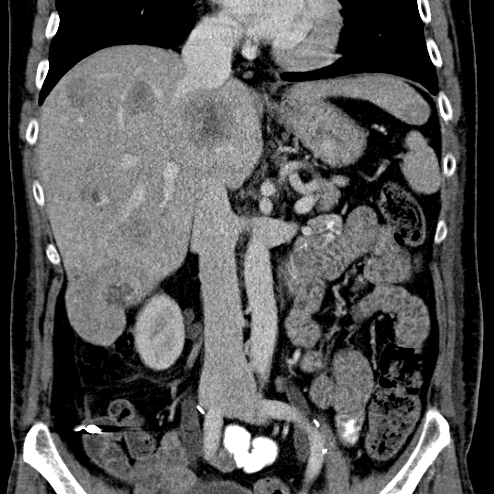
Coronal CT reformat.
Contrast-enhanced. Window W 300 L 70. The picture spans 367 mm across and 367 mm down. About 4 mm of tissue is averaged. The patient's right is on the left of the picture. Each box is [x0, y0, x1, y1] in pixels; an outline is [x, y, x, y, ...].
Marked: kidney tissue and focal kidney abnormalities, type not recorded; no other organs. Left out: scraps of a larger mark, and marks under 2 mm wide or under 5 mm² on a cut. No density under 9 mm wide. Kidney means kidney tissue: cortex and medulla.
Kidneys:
Right kidney [134, 293, 186, 371]. The left kidney is not seen on this cut.
No focal abnormality is marked in the right kidney on this image.